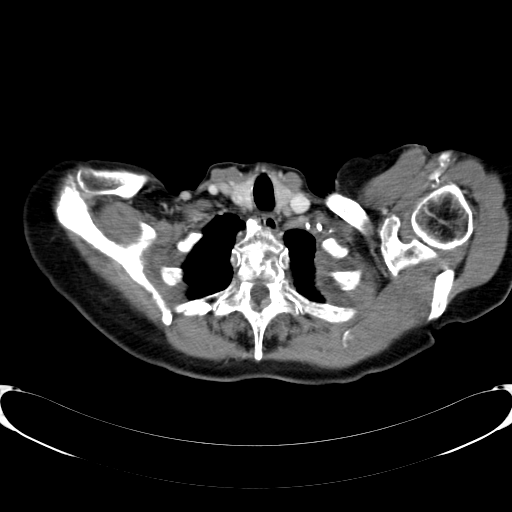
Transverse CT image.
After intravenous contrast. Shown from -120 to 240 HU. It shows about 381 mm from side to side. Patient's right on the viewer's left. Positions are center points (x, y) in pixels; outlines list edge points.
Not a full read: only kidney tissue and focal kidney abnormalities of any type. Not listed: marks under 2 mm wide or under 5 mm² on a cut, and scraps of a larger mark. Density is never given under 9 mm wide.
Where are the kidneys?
The slice lies above the level of the kidneys, by about 19 cm; no kidney tissue is cut.
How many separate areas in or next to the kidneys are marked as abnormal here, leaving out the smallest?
None.